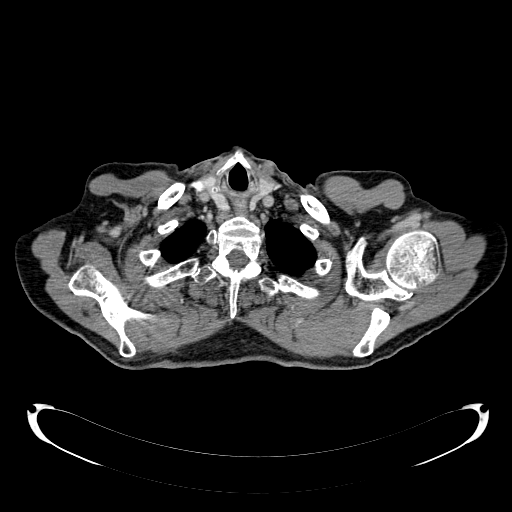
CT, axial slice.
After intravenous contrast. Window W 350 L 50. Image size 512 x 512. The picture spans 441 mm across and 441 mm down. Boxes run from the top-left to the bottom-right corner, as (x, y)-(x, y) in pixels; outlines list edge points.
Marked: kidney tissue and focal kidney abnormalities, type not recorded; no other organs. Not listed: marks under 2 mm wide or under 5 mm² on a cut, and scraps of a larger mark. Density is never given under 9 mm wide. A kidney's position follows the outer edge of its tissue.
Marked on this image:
The slice lies above the level of the kidneys, by about 26 cm; no kidney tissue is cut.